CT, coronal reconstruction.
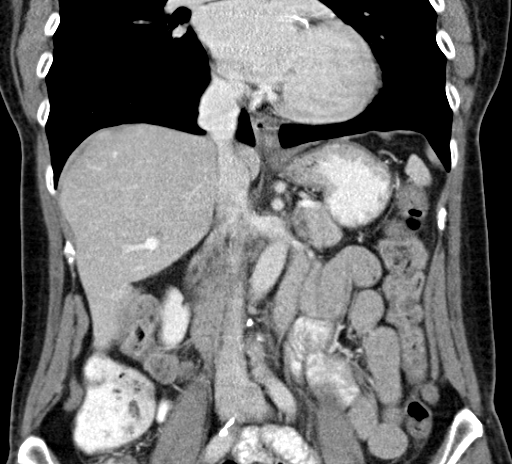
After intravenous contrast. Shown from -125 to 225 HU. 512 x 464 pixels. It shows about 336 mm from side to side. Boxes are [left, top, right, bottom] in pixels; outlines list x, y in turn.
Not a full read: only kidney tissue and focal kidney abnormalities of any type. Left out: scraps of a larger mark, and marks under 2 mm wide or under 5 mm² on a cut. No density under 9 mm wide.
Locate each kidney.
The right renal parenchyma is at [159, 286, 191, 348]. The left kidney is not seen on this cut.
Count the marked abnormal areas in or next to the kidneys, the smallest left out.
None.
No focal abnormality is recorded in the right kidney on this cut.